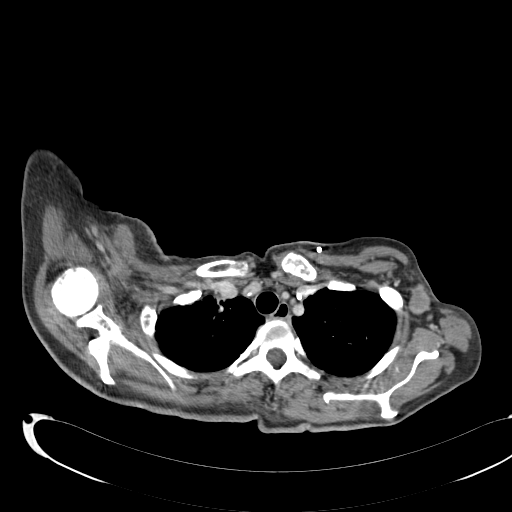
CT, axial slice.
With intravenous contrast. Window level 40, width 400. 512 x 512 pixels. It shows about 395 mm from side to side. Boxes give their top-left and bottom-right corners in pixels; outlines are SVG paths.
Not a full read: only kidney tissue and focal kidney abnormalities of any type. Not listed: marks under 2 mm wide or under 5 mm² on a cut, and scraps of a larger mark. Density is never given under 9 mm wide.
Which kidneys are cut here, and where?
This slice is roughly 19 cm above the level of the kidneys and shows no kidney.
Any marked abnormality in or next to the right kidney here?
No.
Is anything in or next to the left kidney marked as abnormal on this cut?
No.